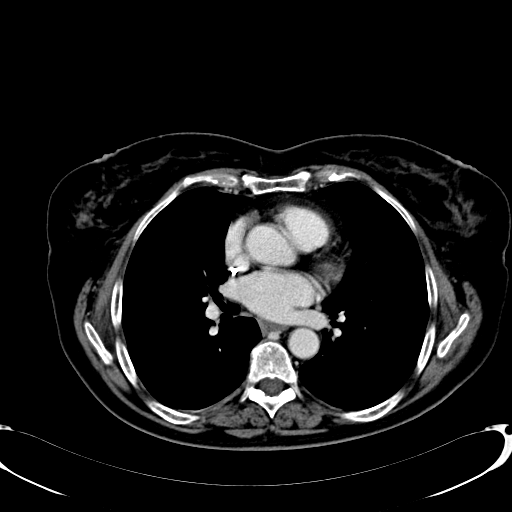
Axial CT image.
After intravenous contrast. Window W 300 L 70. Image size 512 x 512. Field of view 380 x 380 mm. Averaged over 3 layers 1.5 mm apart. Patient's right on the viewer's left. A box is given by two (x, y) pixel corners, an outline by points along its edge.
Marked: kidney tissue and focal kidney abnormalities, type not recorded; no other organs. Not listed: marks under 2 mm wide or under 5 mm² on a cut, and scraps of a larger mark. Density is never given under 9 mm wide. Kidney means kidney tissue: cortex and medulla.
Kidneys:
The slice lies above the level of the kidneys, by roughly 12 cm; no kidney tissue is cut.